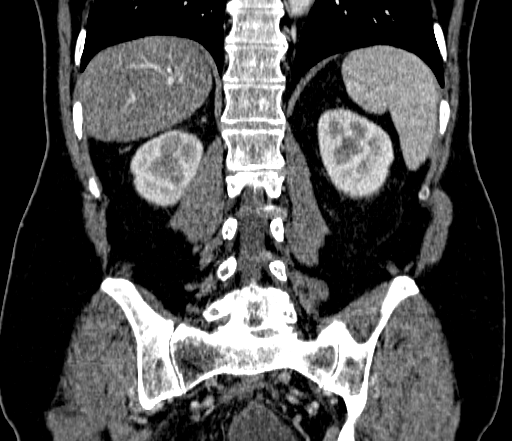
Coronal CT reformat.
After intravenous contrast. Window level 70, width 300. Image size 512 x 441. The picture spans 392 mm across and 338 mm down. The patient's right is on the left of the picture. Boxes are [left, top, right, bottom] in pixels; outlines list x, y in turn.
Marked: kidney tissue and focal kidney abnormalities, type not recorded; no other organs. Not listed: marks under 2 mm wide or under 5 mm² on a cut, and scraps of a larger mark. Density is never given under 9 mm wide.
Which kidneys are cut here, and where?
Right kidney [129, 125, 204, 208]. Left kidney [317, 106, 395, 200].
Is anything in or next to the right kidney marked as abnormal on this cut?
No. No focal abnormality is marked in the right kidney on this image.
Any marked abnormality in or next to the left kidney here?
No. No focal abnormality is marked in the left kidney on this image.